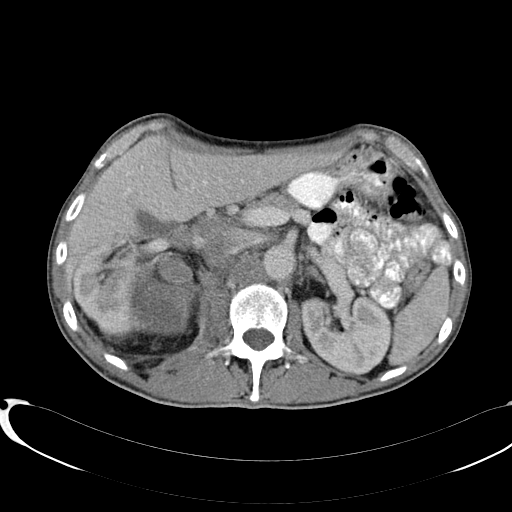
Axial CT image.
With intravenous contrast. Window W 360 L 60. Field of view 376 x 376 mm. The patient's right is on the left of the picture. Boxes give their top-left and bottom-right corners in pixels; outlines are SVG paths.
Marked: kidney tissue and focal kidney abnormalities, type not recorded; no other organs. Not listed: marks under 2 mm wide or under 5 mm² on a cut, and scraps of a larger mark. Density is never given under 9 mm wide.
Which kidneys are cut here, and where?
Right kidney tissue: x1=72 y1=234 x2=141 y2=338. Left kidney x1=300 y1=296 x2=392 y2=376.
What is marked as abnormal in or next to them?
The left kidney shows no marked focal abnormality here.